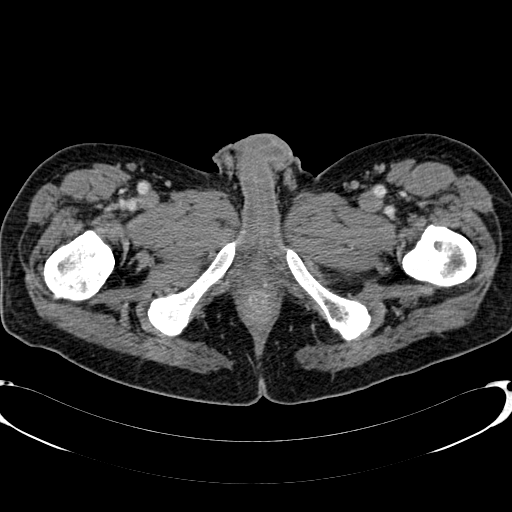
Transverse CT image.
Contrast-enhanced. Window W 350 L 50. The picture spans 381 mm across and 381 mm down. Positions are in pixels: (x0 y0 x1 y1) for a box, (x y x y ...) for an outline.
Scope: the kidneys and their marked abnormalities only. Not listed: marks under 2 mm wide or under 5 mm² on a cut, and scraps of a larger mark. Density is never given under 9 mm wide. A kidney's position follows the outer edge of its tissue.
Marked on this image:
This slice is roughly 25 cm below the level of the kidneys and shows no kidney.